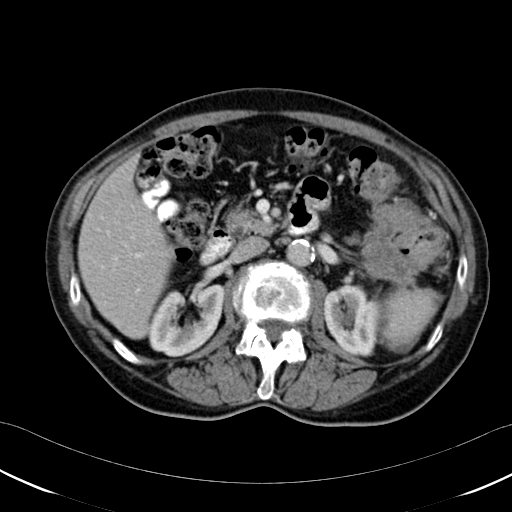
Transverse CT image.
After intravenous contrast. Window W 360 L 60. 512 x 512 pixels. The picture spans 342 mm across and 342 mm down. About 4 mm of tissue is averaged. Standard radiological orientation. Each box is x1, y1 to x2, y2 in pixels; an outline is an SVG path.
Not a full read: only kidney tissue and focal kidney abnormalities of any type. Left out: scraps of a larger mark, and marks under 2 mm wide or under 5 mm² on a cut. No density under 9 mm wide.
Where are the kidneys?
Right kidney tissue: outline M210 286H222L223 291L225 292V301L223 302L222 316L220 317L216 331L213 333V335L202 346L194 350L193 352L188 353L187 355L169 357L162 352H157L156 350H154L151 346L150 325L153 321L154 314L159 309L163 299L171 292H178L183 296V305H181L178 308L177 319L175 320V324L182 328L187 323L195 322L196 320L201 318V314L199 313L201 311L196 307L195 304V295H197L201 290L206 289Z. Left kidney tissue: outline M344 286L358 287L363 290L377 310L376 341L370 353L358 354L349 352L344 349L333 338L327 327L324 315L325 299L328 298L329 293L340 289Z, at the level of its upper pole.
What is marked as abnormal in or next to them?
The left kidney shows no marked focal lesion here.